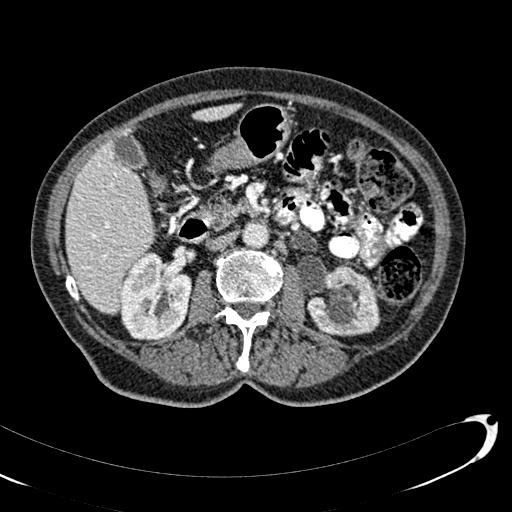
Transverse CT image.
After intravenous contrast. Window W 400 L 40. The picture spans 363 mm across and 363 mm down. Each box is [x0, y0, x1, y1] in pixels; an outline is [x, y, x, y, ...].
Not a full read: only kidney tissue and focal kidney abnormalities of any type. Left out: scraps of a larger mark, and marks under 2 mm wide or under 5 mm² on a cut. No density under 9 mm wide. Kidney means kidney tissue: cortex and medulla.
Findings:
The right renal parenchyma is at [119, 250, 194, 342]. The left renal parenchyma is at [305, 263, 381, 338].
| Finding and side | Description | Size on this cut | Attenuation | Position |
|---|---|---|---|---|
| abnormality, right kidney | - | 9 mm | - | [140, 297, 154, 310] |
No abnormality is recorded in the left kidney on this cut.